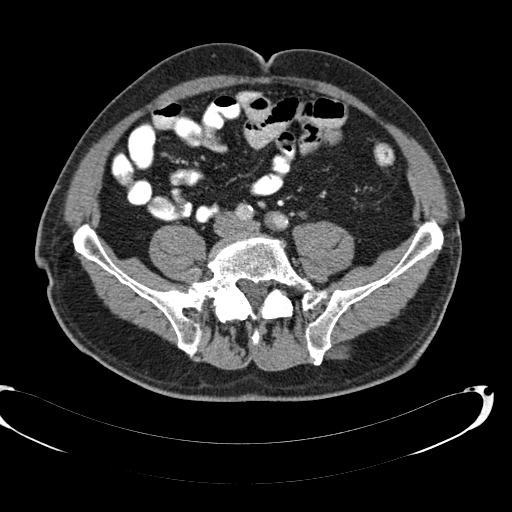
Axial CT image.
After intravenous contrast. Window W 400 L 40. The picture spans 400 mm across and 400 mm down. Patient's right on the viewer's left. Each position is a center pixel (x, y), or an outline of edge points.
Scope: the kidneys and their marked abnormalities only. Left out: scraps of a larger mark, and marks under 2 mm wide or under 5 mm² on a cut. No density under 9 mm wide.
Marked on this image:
No kidney is on this slice, which lies about 5 cm below the level of the kidney.